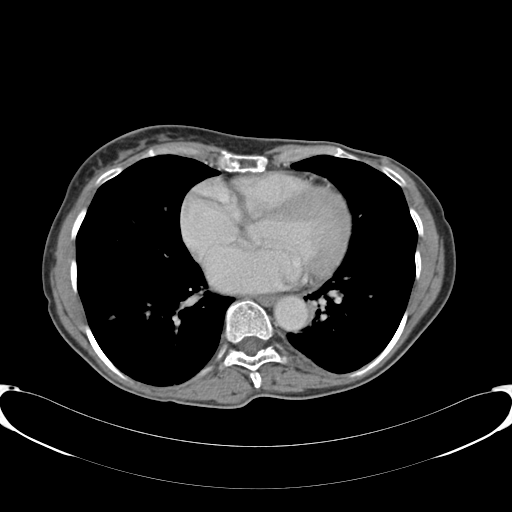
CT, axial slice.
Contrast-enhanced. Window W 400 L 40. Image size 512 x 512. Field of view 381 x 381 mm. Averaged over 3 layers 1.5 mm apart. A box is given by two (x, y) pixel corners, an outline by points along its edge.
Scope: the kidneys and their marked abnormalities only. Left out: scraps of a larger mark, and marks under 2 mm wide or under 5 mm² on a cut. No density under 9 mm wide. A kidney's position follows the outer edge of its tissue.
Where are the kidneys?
The slice lies above the level of the kidneys, by about 8 cm; no kidney tissue is cut.
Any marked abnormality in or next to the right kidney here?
No.
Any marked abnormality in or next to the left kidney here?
No.